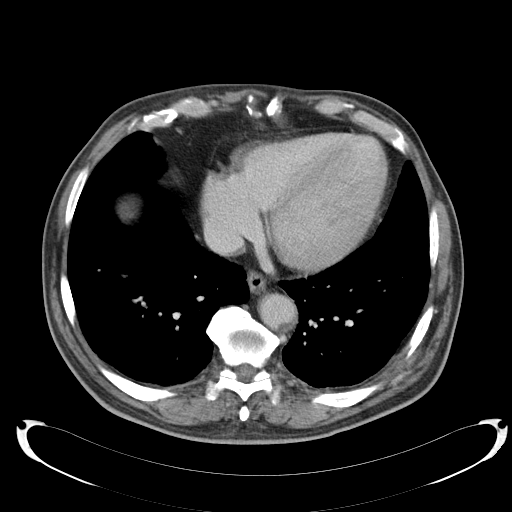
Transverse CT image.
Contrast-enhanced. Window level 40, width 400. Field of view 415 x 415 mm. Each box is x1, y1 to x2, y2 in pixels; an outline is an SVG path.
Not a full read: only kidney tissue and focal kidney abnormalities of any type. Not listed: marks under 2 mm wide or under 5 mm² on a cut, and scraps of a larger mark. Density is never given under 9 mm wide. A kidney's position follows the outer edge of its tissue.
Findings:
The slice lies above the level of the kidneys, by about 10 cm; no kidney tissue is cut.